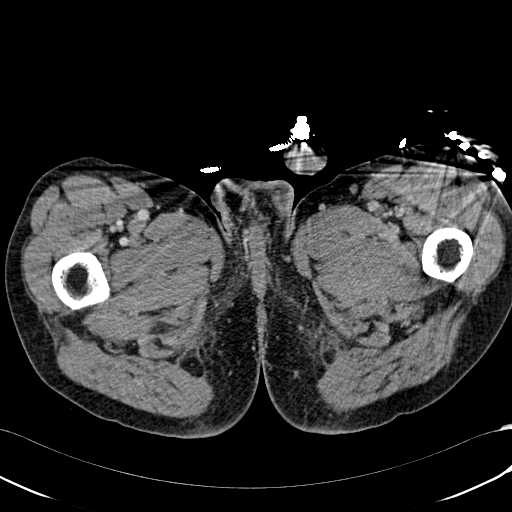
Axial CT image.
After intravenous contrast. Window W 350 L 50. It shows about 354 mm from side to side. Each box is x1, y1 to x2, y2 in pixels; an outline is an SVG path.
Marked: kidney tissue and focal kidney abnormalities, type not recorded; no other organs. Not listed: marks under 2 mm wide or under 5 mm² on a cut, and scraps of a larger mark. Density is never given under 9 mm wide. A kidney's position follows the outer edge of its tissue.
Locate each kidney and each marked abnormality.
The slice lies below the level of the kidneys, by about 24 cm; no kidney tissue is cut.